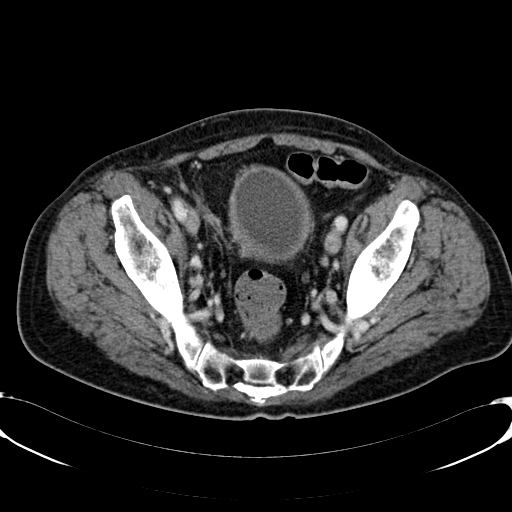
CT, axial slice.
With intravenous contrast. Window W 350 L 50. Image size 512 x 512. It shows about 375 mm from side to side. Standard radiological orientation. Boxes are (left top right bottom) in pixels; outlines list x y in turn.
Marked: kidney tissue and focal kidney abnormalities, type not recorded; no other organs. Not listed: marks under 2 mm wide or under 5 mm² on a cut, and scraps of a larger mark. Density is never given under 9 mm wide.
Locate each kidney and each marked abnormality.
No kidney is on this slice, which lies roughly 13 cm below the level of the kidneys.